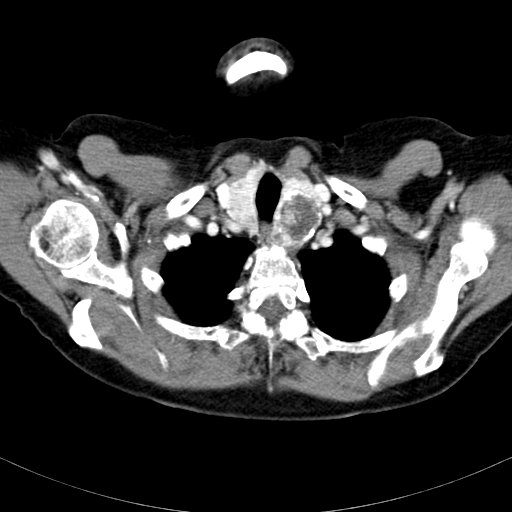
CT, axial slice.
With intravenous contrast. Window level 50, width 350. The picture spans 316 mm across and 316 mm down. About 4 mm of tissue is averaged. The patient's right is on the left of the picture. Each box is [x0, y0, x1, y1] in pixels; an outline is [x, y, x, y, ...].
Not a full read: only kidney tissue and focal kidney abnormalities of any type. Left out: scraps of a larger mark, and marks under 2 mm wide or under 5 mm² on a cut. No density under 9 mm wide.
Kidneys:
The slice lies above the level of the kidneys, by about 18 cm; no kidney tissue is cut.